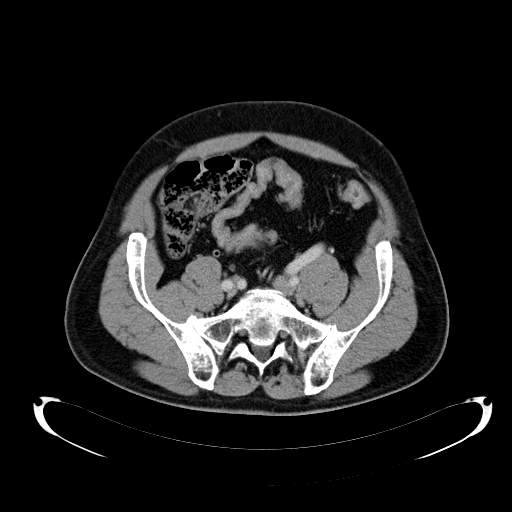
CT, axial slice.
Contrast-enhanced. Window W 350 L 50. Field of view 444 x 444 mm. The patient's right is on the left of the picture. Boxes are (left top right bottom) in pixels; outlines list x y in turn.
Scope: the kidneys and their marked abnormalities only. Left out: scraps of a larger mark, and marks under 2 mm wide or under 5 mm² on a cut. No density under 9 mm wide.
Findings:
This slice is roughly 7 cm below the level of the kidneys and shows no kidney.